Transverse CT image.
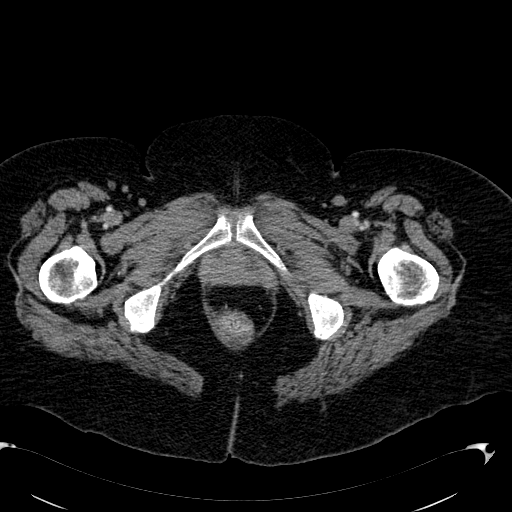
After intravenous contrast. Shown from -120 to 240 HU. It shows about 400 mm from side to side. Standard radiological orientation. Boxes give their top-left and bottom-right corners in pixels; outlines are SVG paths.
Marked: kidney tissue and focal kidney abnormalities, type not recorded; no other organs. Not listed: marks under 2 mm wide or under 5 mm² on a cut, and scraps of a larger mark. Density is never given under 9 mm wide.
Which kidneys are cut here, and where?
This slice is roughly 22 cm below the level of the kidneys and shows no kidney.
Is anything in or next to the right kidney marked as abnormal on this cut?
No.
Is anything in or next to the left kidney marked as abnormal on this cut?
No.